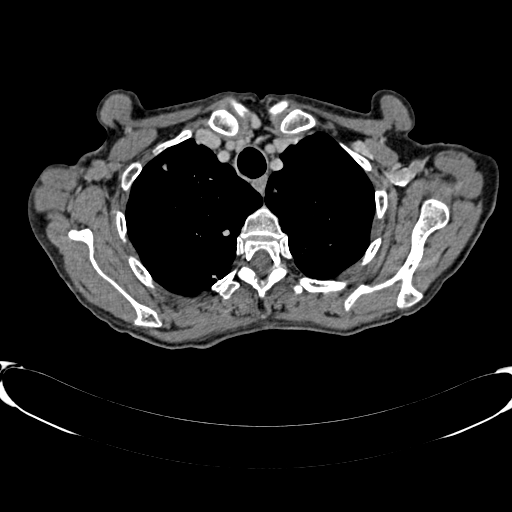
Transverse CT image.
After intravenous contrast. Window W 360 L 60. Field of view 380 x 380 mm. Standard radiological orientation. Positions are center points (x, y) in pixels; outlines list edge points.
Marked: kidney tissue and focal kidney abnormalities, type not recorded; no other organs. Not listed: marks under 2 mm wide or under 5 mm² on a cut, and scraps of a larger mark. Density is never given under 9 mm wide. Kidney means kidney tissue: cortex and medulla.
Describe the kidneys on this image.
The slice lies above the level of the kidneys, by about 20 cm; no kidney tissue is cut.